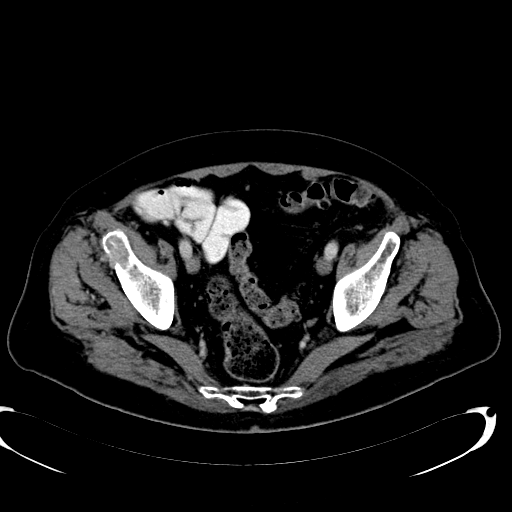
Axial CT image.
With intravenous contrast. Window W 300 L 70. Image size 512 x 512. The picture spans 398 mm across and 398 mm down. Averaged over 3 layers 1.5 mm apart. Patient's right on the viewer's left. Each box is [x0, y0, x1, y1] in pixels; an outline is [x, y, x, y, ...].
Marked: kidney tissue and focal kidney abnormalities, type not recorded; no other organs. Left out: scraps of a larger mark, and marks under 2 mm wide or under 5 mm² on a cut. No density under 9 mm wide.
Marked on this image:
This slice is about 14 cm below the level of the kidneys and shows no kidney.